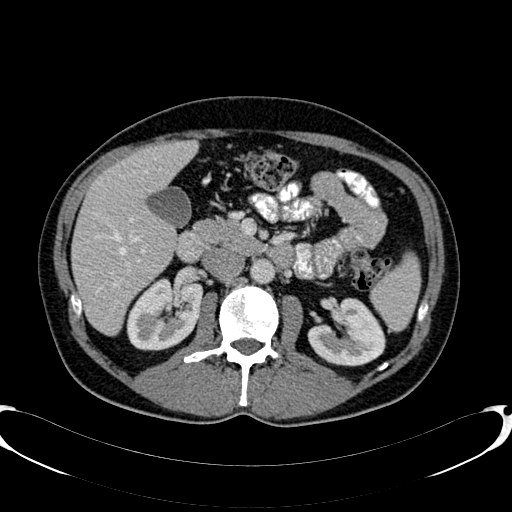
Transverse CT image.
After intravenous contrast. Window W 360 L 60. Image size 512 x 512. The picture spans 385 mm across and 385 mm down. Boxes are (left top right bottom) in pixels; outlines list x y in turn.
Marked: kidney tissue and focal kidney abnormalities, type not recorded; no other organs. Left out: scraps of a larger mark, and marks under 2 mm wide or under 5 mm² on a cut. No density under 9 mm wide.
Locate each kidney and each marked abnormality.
The right renal parenchyma is at (126 278 204 352). The left renal parenchyma is at (307 297 387 367), cut through its interpolar region.
No focal abnormality is recorded in either kidney on this cut.